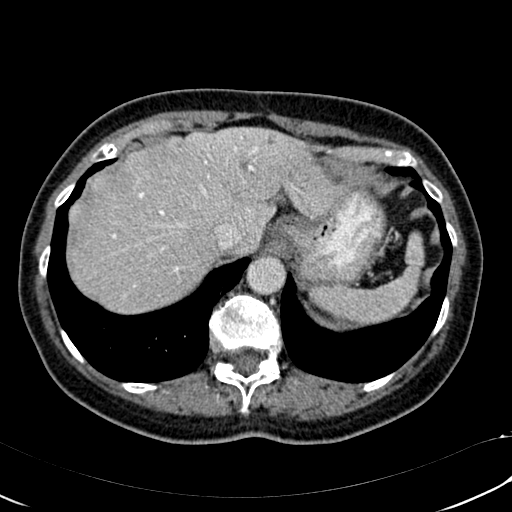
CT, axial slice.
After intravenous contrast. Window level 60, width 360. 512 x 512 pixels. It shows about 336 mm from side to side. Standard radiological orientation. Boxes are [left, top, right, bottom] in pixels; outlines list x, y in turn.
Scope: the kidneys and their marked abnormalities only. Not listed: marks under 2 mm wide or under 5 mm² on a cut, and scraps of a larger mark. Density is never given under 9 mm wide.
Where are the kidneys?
No kidney is on this slice, which lies roughly 3 cm above the level of the kidneys.
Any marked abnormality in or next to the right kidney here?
No.
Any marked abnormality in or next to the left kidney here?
No.